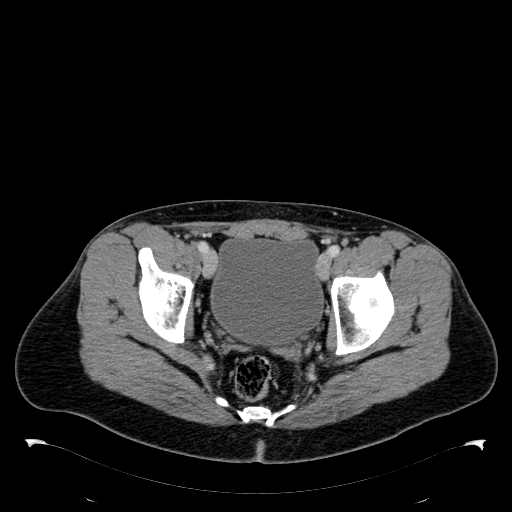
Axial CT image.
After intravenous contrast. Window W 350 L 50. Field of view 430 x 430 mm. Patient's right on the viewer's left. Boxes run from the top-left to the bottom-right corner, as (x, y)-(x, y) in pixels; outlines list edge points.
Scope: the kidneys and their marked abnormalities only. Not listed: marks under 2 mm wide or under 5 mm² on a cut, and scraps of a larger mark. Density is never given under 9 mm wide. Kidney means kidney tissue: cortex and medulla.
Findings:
This slice is about 18 cm below the level of the kidneys and shows no kidney.